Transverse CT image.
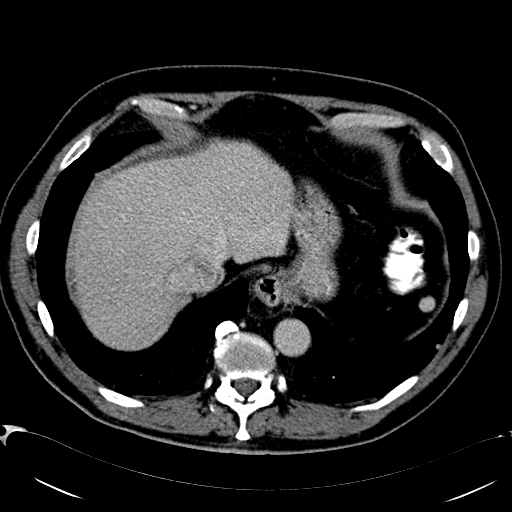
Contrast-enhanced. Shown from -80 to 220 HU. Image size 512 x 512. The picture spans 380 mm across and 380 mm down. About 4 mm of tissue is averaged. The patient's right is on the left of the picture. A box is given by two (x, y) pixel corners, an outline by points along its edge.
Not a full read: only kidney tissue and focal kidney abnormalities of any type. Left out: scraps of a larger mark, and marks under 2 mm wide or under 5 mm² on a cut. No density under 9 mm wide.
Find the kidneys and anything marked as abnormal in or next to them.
The slice lies above the level of the kidney, by roughly 5 cm; no kidney tissue is cut.